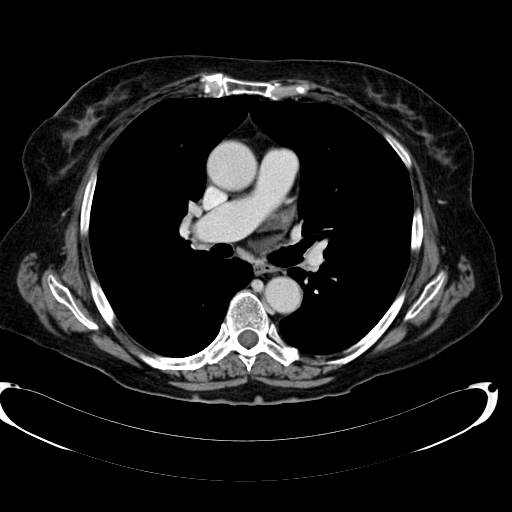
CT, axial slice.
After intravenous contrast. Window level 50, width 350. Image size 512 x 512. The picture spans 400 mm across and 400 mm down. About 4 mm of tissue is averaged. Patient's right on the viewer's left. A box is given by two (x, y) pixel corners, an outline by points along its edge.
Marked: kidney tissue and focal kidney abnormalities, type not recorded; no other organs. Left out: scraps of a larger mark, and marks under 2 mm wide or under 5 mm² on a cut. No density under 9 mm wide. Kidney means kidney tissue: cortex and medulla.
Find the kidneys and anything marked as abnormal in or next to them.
No kidney is on this slice, which lies roughly 16 cm above the level of the kidneys.